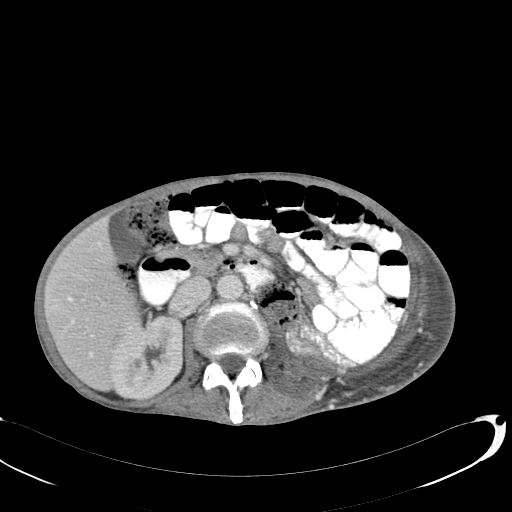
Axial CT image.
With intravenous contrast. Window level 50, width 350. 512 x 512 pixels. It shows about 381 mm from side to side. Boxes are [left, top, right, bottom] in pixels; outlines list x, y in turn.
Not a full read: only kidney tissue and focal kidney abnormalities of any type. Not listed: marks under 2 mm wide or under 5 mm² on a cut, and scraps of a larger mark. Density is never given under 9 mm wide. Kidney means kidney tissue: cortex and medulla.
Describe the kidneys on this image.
Right kidney [108, 315, 184, 402], at the level of its upper pole. The left kidney is absent.
The right kidney shows no marked abnormality here.